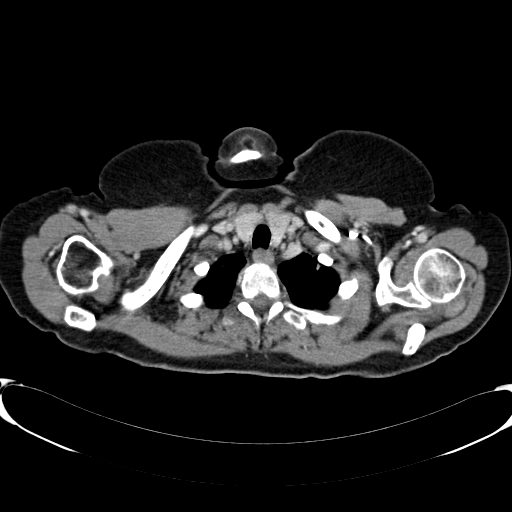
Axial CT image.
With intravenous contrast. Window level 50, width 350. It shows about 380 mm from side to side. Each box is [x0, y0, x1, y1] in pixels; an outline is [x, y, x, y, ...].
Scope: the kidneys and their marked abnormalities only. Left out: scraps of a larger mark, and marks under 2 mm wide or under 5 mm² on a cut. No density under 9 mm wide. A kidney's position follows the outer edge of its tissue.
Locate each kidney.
No kidney is on this slice, which lies roughly 19 cm above the level of the kidneys.
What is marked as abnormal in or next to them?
None.